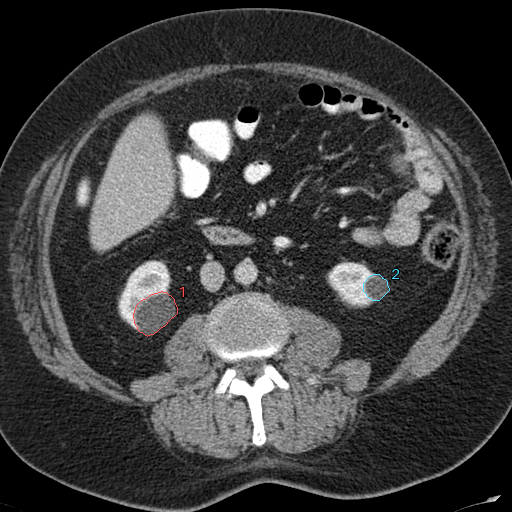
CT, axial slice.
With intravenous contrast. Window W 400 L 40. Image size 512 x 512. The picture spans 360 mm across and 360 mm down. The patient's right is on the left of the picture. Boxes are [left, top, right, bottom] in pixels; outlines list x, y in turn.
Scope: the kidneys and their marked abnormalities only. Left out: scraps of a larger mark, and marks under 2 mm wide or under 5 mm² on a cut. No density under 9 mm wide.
Right kidney tissue: outline [148, 262, 160, 262, 165, 266, 169, 273, 170, 285, 166, 294, 162, 293, 152, 296, 138, 306, 135, 314, 136, 323, 139, 327, 139, 331, 136, 331, 121, 315, 120, 299, 121, 294, 126, 287, 126, 284, 131, 274, 138, 267]; the slice crosses its lower pole. Left kidney tissue: outline [342, 263, 360, 264, 372, 272, 374, 276, 370, 278, 365, 284, 365, 291, 370, 297, 376, 300, 371, 306, 354, 308, 350, 307, 330, 284, 328, 281, 329, 274, 335, 267], at the level of its lower pole.
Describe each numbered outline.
1. Abnormality of the right kidney, posterior part, 32 x 23 mm, attenuation near 10 HU, near water density, darker than the nearby kidney tissue (about 160 HU).
2. The left kidney has an abnormality of 17 x 17 mm, lateral part, mean about 5 HU, near water density, darker than the nearby kidney tissue (about 160 HU).